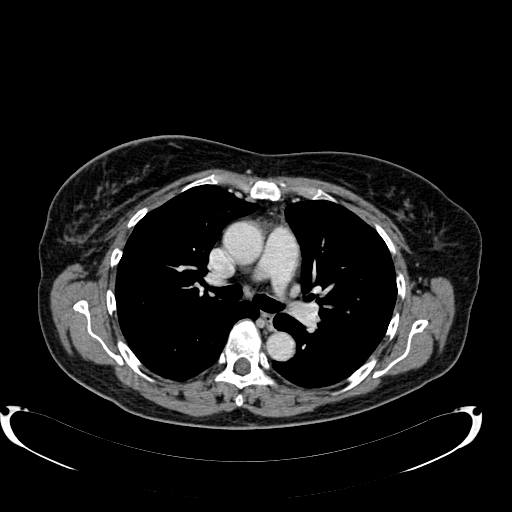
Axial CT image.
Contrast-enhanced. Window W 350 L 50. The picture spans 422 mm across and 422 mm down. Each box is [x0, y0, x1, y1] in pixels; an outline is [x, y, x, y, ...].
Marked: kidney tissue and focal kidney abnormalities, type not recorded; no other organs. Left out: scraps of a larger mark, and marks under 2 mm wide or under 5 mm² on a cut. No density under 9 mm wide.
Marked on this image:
This slice is roughly 14 cm above the level of the kidneys and shows no kidney.